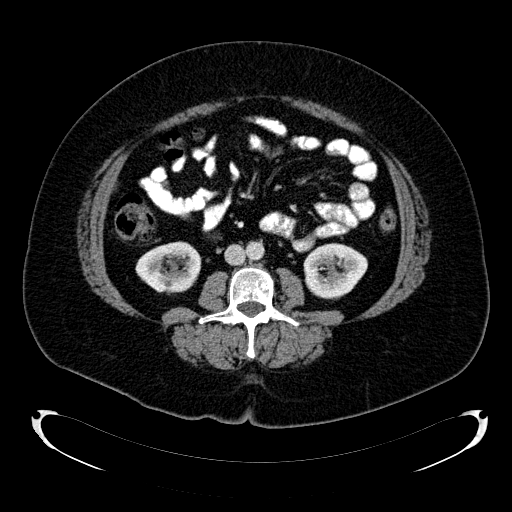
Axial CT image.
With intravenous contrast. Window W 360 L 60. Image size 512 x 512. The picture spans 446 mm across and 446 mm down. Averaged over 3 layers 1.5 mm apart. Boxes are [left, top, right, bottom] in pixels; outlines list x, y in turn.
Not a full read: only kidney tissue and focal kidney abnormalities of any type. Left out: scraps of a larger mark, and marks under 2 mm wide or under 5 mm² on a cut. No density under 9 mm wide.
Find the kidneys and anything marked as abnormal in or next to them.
Right kidney [135, 240, 203, 295]. Left kidney tissue: [302, 241, 370, 300], at the level of its lower pole.
| Finding | Site and notes | Size | Density | Location |
|---|---|---|---|---|
| lesion, right kidney | posterior part | 6 x 5 mm | - | [164, 280, 173, 288] |
No lesion is recorded in the left kidney on this cut.